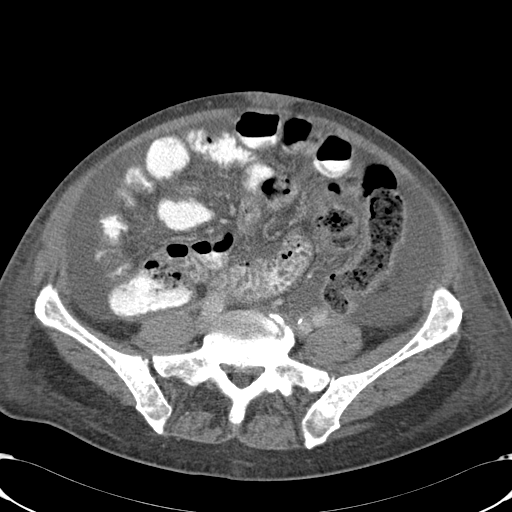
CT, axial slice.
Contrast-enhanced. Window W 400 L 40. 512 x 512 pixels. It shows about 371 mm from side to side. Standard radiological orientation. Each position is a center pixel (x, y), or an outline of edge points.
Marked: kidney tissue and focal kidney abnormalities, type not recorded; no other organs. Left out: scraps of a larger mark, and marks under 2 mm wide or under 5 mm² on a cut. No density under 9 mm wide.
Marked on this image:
No kidney is on this slice, which lies roughly 4 cm below the level of the kidneys.